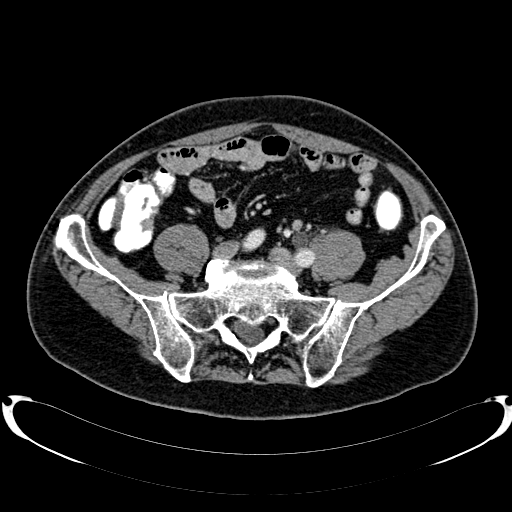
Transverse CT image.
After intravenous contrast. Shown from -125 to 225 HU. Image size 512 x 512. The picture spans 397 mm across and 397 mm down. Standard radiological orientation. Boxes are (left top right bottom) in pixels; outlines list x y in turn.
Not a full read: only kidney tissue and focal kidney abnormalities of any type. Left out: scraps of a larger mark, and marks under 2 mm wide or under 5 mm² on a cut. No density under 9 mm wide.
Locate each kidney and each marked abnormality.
No kidney is on this slice, which lies roughly 6 cm below the level of the kidneys.